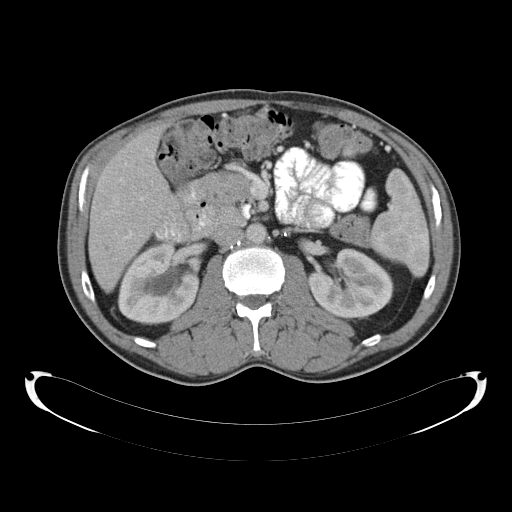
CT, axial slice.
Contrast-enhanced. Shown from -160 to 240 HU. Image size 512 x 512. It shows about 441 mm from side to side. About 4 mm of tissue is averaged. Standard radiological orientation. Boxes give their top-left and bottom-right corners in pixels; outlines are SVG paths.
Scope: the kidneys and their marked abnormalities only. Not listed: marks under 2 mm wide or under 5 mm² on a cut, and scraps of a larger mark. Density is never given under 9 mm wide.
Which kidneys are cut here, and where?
Right kidney tissue: outline M167 243L173 244L175 249L172 253V261L170 262V268L166 273L161 275L158 279L154 281L152 285L153 294L155 296H166L171 294L173 290L178 286L182 275H184L187 272H193L199 279V286L197 287L194 302L178 318L173 319L171 322H136L135 320L123 315L120 310V306L118 305V296L120 295L123 277L127 272L132 261L139 254H141L147 248Z; the slice crosses its interpolar region. Left kidney tissue: outline M346 248L349 250H355L363 253L374 260L388 273L392 282V295L390 301L381 310L368 317L341 318L332 315L329 311L320 307L316 299L312 295L309 276L316 271H322L328 276H330L335 282L339 283L343 289L346 287L345 276L339 268L337 262L339 252L345 250Z; the slice crosses its interpolar region.
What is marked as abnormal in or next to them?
No focal abnormality is recorded in either kidney on this cut.